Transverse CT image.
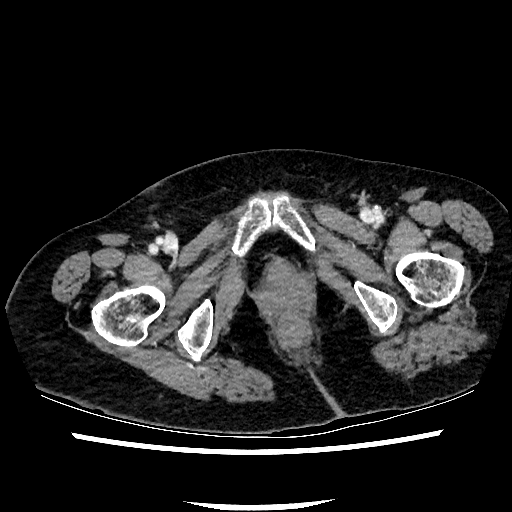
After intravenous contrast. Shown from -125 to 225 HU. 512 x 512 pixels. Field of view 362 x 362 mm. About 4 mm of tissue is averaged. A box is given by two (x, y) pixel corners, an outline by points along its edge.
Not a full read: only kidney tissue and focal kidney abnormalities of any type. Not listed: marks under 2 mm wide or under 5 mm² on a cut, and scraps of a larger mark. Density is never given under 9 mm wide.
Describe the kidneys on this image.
No kidney is on this slice, which lies roughly 18 cm below the level of the kidneys.